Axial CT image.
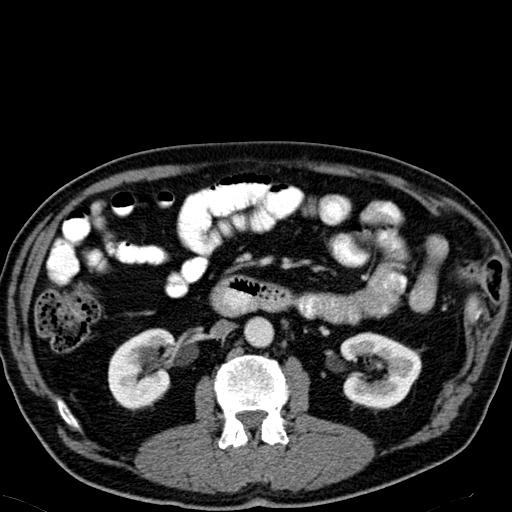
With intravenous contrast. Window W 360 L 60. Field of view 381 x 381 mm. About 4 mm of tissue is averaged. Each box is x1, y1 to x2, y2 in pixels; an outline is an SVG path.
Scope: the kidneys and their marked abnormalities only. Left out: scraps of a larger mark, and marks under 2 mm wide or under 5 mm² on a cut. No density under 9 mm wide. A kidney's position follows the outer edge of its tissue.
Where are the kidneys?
Right kidney x1=107 y1=327 x2=177 y2=412. Left kidney x1=339 y1=331 x2=423 y2=411.
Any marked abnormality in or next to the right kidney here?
No. No abnormality is recorded in the right kidney on this cut.
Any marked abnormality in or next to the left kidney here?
No. No abnormality is recorded in the left kidney on this cut.